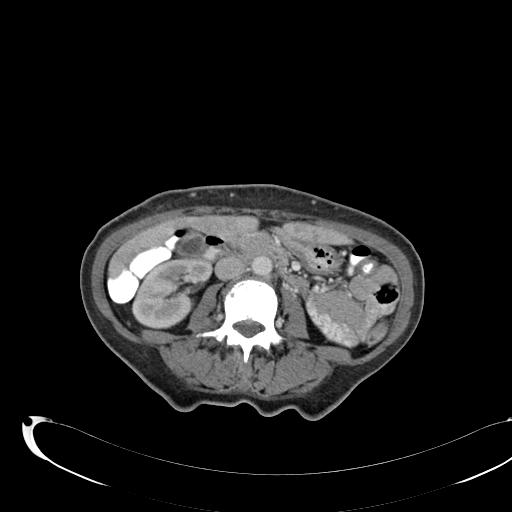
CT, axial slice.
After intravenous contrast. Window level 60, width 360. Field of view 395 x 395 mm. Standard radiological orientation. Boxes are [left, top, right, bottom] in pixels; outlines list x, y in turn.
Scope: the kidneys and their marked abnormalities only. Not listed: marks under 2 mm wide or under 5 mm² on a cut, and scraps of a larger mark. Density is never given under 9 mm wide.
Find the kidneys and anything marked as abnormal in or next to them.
Right kidney tissue: outline [171, 260, 208, 261, 211, 263, 211, 276, 205, 280, 194, 280, 185, 276, 182, 277, 176, 283, 176, 287, 164, 298, 169, 300, 177, 296, 188, 297, 190, 300, 190, 309, 188, 316, 183, 318, 181, 321, 177, 322, 172, 327, 152, 328, 138, 320, 134, 314, 133, 305, 144, 279, 154, 269]. No left kidney on this image.
No focal abnormality is marked in the right kidney on this image.